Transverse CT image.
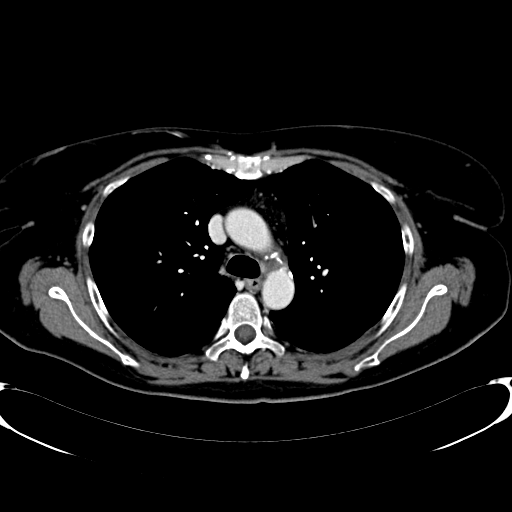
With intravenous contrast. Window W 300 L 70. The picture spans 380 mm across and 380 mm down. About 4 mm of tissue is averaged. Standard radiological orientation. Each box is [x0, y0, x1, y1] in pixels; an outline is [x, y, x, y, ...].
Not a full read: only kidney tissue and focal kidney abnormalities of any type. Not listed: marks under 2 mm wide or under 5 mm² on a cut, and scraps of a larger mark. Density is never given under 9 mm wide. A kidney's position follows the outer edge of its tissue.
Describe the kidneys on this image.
The slice lies above the level of the kidney, by roughly 19 cm; no kidney tissue is cut.